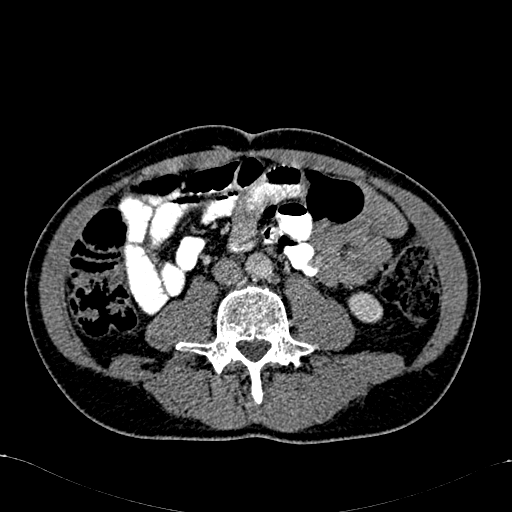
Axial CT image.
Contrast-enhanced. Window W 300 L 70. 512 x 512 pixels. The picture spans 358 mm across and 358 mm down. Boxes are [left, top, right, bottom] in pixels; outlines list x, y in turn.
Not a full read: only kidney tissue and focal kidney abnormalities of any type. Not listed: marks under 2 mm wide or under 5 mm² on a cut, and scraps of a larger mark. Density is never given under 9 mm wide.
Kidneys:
The right kidney is not seen on this cut. Left kidney tissue: [346, 290, 385, 327], cut through its lower pole.
No focal lesion is recorded in the left kidney on this cut.